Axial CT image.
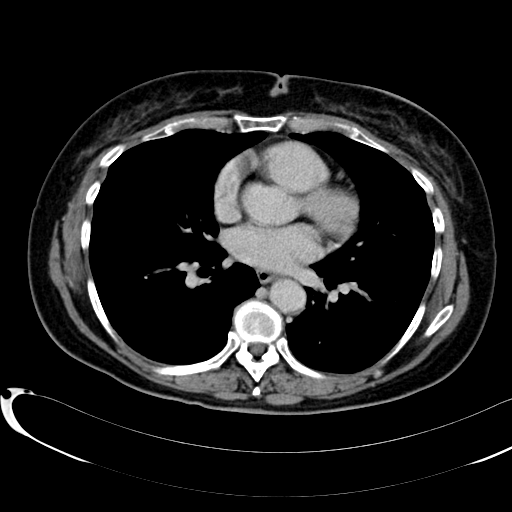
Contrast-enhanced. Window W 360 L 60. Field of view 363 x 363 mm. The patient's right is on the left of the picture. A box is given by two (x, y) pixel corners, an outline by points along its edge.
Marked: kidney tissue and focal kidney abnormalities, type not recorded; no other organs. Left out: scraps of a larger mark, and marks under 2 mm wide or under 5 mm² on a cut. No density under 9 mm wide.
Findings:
No kidney is on this slice, which lies roughly 12 cm above the level of the kidneys.